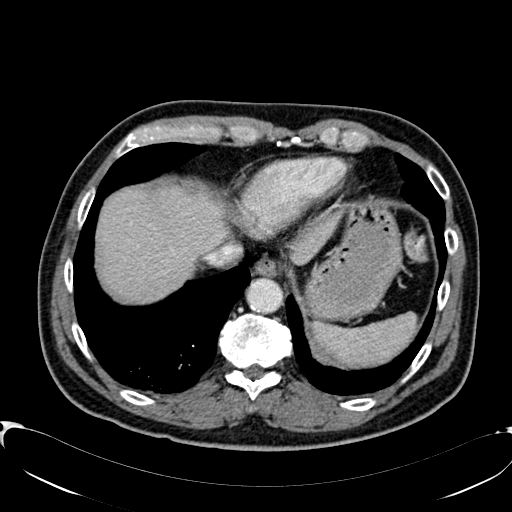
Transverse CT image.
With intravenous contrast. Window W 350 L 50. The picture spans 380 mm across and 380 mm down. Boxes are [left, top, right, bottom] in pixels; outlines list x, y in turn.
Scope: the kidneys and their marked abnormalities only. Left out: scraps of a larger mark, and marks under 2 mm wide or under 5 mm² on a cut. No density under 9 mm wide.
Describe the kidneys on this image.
No kidney is on this slice, which lies about 4 cm above the level of the kidney.